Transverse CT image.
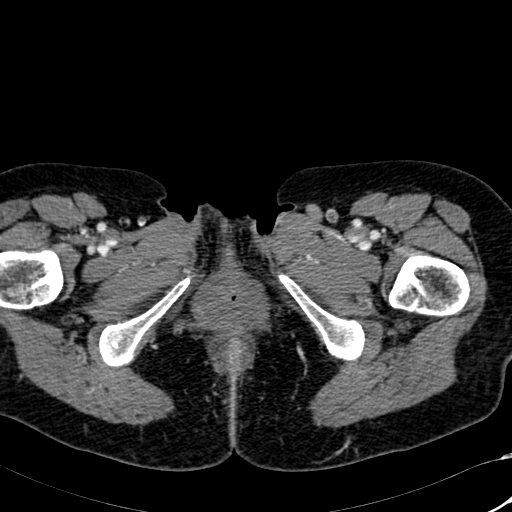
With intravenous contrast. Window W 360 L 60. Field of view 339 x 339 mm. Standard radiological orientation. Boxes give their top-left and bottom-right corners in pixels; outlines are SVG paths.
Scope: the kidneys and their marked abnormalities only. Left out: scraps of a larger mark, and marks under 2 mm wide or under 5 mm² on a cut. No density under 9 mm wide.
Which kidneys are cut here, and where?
This slice is about 22 cm below the level of the kidney and shows no kidney.
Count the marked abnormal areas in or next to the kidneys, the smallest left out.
None.